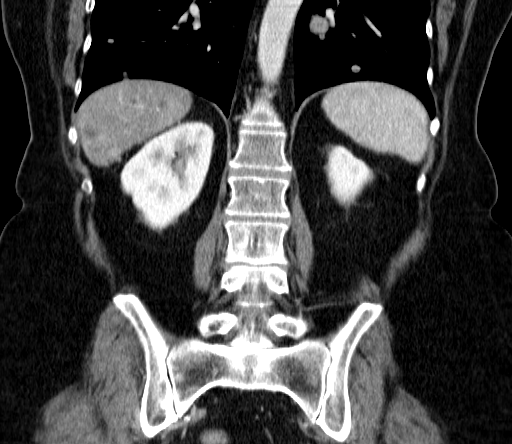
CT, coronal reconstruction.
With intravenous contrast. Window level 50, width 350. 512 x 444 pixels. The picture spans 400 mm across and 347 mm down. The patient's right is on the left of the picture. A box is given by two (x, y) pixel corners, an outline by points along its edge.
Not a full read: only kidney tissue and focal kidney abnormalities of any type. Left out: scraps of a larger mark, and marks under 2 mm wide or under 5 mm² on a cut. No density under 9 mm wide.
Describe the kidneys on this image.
Right kidney tissue: outline (193, 122) (201, 122) (206, 125) (209, 125) (212, 129) (214, 137) (210, 166) (206, 175) (205, 182) (197, 198) (188, 209) (180, 215) (177, 220) (172, 224) (167, 226) (163, 230) (156, 230) (148, 224) (142, 217) (141, 213) (133, 201) (133, 198) (124, 191) (121, 180) (122, 173) (124, 168) (133, 157) (151, 140) (180, 125) (189, 124). Left kidney tissue: outline (337, 146) (346, 148) (357, 159) (360, 159) (369, 168) (372, 174) (371, 180) (367, 183) (353, 201) (339, 201) (335, 197) (332, 187) (330, 185) (328, 176) (329, 156) (332, 150).
No abnormality is recorded in either kidney on this cut.